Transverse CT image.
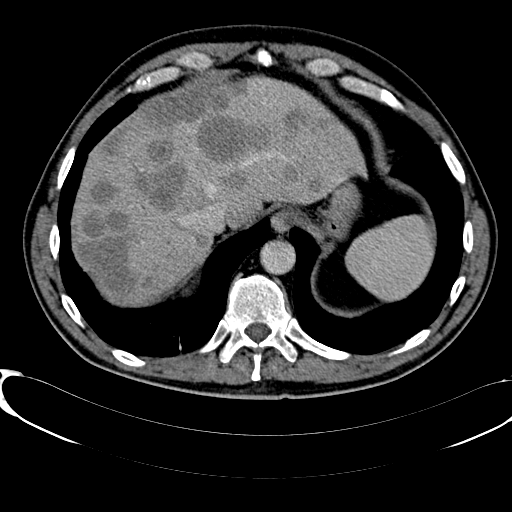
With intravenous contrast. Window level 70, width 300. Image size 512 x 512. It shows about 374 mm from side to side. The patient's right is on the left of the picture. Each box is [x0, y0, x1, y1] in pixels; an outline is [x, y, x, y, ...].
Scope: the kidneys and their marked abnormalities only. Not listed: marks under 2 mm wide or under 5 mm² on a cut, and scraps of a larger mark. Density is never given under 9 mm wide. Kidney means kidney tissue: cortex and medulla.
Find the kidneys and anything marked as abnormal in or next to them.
This slice is roughly 3 cm above the level of the kidneys and shows no kidney.